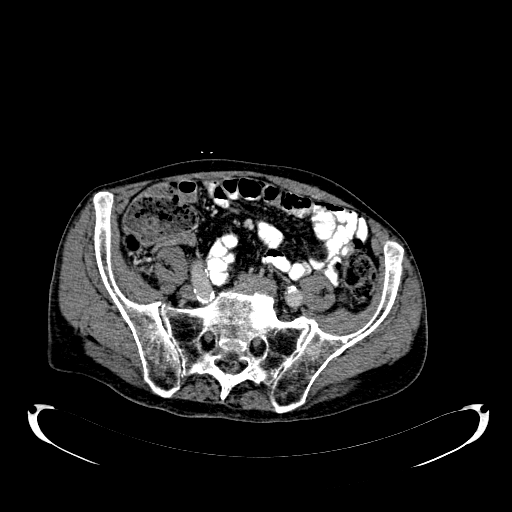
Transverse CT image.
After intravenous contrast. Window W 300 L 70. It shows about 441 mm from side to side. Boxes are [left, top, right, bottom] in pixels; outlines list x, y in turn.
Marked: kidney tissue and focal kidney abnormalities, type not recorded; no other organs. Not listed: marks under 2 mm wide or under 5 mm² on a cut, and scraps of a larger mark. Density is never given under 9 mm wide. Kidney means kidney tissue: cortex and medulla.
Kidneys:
The slice lies below the level of the kidneys, by roughly 3 cm; no kidney tissue is cut.